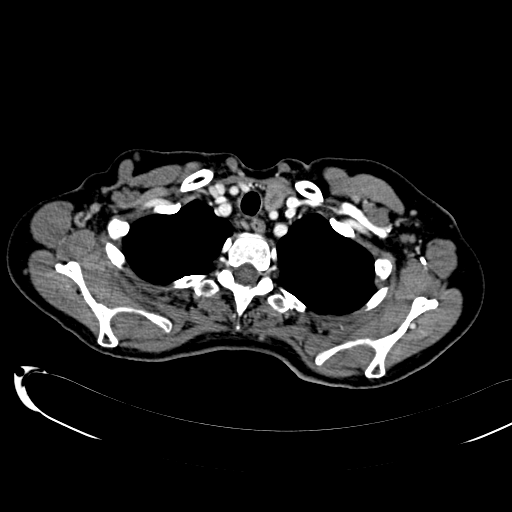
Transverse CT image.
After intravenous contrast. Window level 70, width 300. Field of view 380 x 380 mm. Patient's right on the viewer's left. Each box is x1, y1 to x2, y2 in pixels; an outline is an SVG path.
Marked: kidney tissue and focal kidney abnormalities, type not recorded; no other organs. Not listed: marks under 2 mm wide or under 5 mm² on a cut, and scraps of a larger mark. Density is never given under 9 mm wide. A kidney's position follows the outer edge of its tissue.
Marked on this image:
No kidney is on this slice, which lies about 22 cm above the level of the kidneys.